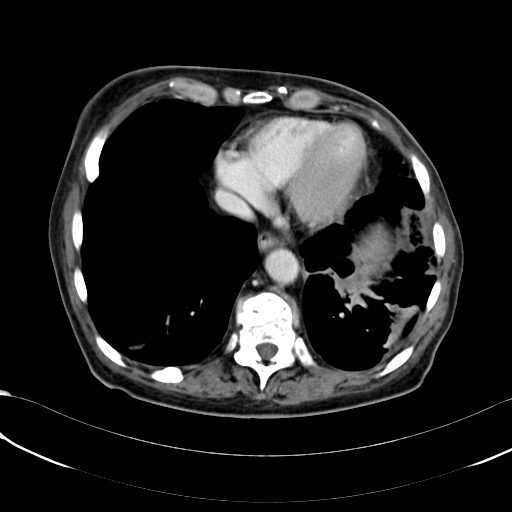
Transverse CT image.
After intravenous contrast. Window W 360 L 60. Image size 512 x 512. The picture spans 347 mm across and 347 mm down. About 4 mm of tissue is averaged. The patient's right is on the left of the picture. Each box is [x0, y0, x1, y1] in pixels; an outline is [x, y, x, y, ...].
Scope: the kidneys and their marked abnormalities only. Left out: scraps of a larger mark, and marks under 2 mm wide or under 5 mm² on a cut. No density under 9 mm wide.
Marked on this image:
No kidney is on this slice, which lies about 4 cm above the level of the kidneys.